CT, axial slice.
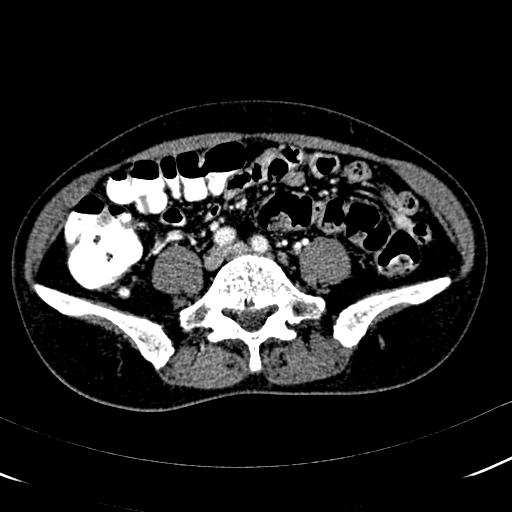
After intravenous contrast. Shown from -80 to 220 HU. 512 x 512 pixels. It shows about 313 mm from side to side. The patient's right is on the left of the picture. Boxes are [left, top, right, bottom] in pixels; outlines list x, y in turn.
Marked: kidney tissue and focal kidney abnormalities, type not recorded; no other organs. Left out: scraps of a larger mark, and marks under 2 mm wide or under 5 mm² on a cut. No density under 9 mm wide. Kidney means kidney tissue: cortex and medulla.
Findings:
The slice lies below the level of the kidneys, by about 5 cm; no kidney tissue is cut.